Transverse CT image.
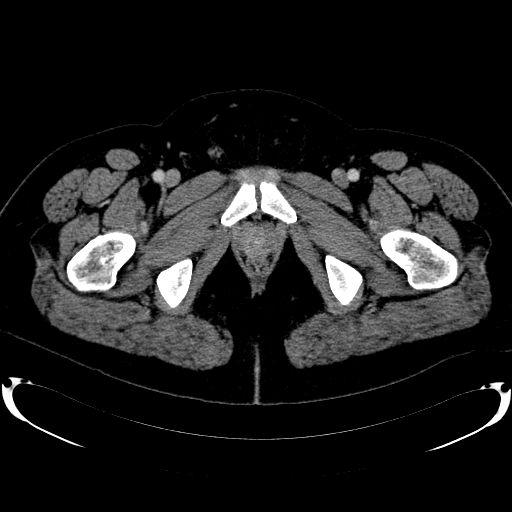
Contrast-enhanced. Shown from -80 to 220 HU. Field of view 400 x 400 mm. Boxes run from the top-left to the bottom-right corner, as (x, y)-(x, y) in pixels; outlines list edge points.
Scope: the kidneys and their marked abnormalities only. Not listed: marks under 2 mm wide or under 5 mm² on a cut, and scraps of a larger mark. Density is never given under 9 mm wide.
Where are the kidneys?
The slice lies below the level of the kidneys, by about 22 cm; no kidney tissue is cut.
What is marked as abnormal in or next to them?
None.